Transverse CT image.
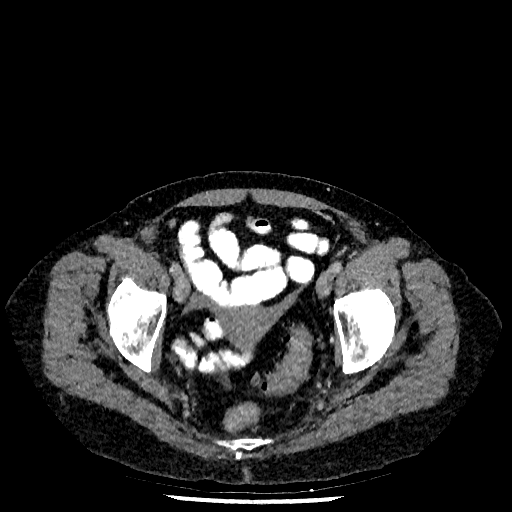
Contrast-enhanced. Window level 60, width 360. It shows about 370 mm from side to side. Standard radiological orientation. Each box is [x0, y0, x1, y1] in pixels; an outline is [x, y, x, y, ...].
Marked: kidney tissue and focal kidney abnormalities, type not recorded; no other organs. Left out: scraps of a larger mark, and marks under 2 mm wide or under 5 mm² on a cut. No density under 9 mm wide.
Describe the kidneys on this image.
This slice is about 12 cm below the level of the kidneys and shows no kidney.